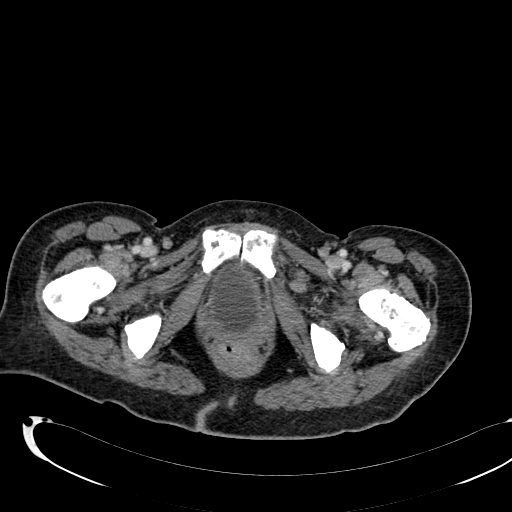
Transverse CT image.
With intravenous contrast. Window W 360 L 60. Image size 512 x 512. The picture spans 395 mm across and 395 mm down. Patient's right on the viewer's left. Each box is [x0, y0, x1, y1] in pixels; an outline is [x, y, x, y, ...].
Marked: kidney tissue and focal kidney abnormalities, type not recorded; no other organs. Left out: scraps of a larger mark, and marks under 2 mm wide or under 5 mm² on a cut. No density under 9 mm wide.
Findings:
The slice lies below the level of the kidneys, by about 16 cm; no kidney tissue is cut.